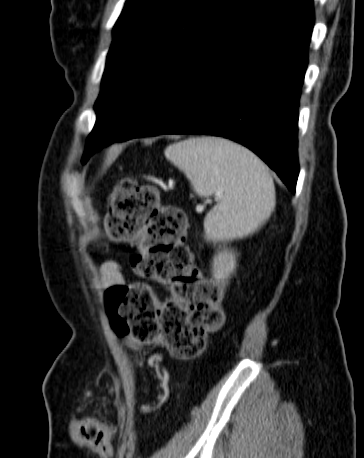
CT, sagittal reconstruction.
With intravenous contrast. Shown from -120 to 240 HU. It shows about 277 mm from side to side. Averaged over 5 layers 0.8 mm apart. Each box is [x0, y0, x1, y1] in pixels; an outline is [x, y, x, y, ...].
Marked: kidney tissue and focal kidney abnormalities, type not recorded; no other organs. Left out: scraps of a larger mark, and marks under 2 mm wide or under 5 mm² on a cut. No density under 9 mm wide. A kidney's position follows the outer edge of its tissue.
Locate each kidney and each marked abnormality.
Left kidney tissue: outline [223, 249, 227, 249, 230, 252, 234, 253, 234, 256, 236, 258, 236, 266, 235, 270, 229, 280, 222, 284, 218, 280, 216, 280, 213, 275, 213, 262, 214, 261, 213, 259, 215, 255].
No focal abnormality is recorded in the left kidney on this cut.